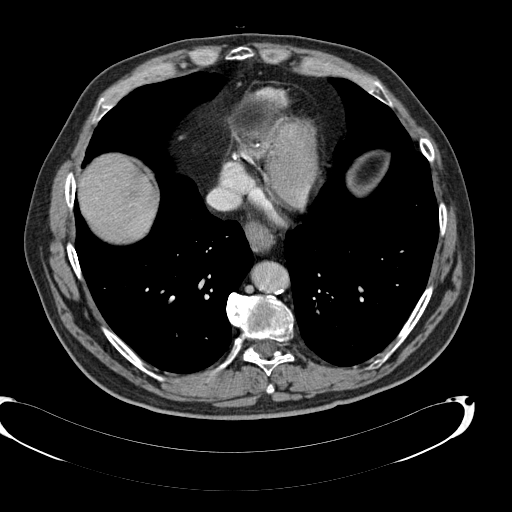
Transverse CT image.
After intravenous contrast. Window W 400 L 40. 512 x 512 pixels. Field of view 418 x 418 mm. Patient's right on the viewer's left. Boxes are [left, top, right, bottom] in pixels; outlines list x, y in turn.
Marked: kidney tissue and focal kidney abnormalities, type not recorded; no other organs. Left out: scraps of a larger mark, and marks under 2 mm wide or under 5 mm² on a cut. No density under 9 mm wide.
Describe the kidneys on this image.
No kidney is on this slice, which lies about 8 cm above the level of the kidneys.